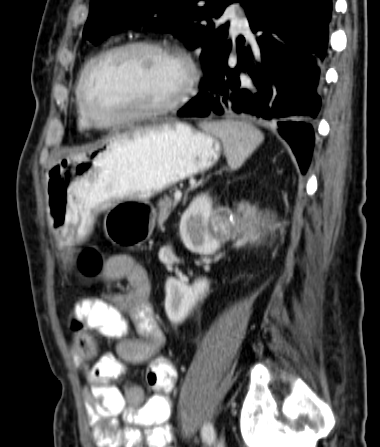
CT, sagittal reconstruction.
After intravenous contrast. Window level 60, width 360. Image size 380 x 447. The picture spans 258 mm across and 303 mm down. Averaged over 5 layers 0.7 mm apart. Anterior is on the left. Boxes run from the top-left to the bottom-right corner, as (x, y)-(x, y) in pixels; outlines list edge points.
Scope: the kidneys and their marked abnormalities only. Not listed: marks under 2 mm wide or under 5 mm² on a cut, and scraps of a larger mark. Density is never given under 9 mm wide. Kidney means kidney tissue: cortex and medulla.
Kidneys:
Left kidney tissue: in two parts, outline (168, 277) (175, 277) (178, 280) (187, 280) (190, 283) (194, 282) (198, 277) (206, 277) (209, 281) (208, 291) (199, 302) (193, 313) (179, 324) (174, 324) (168, 318) (165, 311) (165, 286) and outline (199, 196) (207, 196) (215, 203) (222, 207) (216, 208) (213, 211) (208, 220) (206, 227) (213, 236) (212, 238) (223, 242) (223, 245) (221, 249) (216, 250) (209, 256) (202, 256) (192, 252) (182, 241) (180, 234) (180, 222) (182, 218) (193, 199).
The left kidney has a focal abnormality of 50 x 28 mm, posterior part, outline (239, 203) (251, 204) (251, 206) (256, 210) (263, 210) (269, 213) (274, 213) (275, 218) (280, 224) (279, 228) (274, 231) (269, 231) (268, 231) (271, 232) (269, 236) (263, 236) (259, 239) (263, 243) (244, 244) (234, 239) (229, 239) (227, 241) (218, 241) (216, 239) (212, 239) (213, 236) (209, 233) (206, 225) (213, 210) (215, 208) (227, 208) (229, 210) (236, 211) (238, 209) (237, 204); about 75 HU inside, hypodense to the adjacent parenchyma (125 HU).